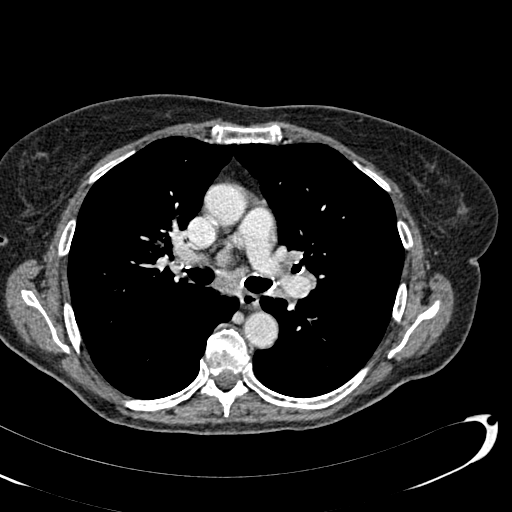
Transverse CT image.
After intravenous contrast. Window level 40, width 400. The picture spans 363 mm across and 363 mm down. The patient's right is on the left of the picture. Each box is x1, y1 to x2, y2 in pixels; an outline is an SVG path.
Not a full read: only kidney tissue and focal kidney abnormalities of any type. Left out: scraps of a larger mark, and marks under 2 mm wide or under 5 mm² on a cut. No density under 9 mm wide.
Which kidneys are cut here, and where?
This slice is roughly 15 cm above the level of the kidneys and shows no kidney.
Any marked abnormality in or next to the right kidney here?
No.
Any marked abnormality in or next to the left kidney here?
No.